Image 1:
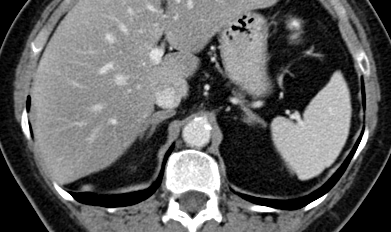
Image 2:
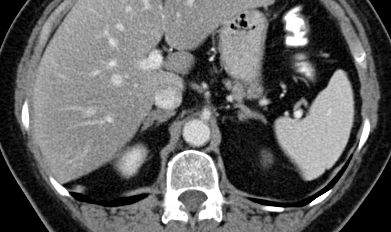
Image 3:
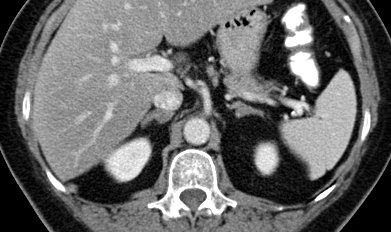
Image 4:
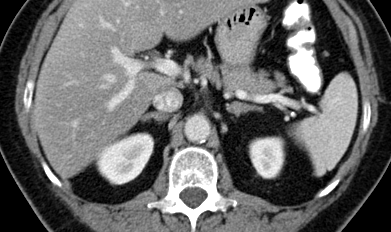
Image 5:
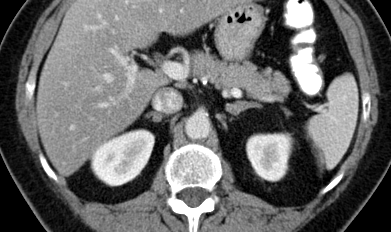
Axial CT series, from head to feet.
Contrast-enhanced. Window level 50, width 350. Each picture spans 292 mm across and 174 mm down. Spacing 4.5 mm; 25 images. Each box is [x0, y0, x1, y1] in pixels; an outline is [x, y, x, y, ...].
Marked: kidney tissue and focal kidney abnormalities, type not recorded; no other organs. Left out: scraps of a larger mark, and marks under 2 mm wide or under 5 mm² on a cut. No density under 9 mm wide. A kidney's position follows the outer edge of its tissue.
The right kidney comes into view on image 2. The left kidney comes into view on image 3. Images 1 to 5: no lesion recorded.
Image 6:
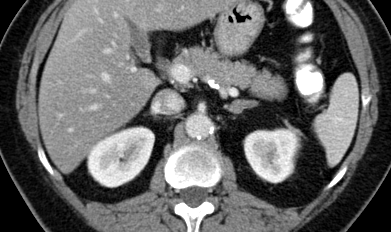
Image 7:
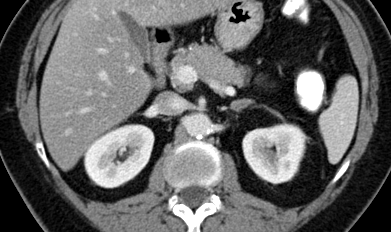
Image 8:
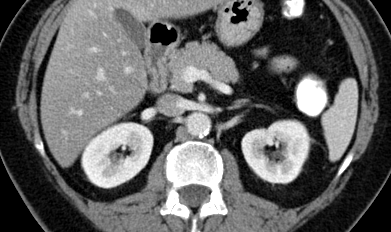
On image 6, right kidney [85, 125, 157, 190] and left kidney [242, 127, 301, 185]. No lesion is marked on images 6 to 8.
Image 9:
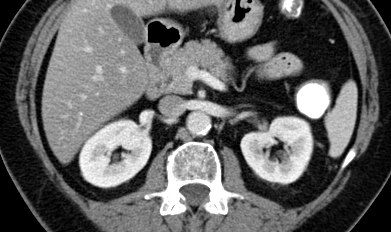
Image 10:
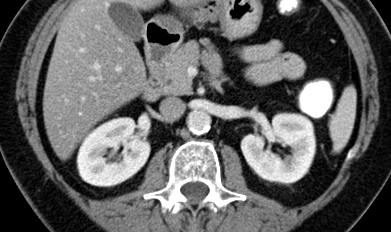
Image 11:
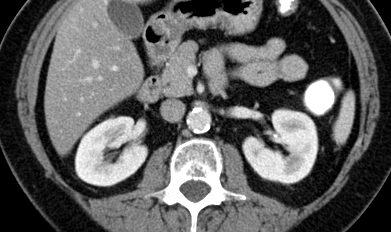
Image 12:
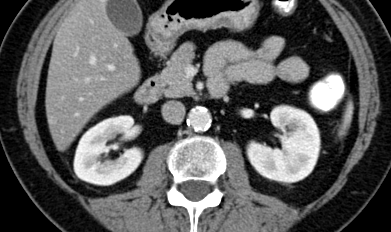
On image 10, right kidney [75, 115, 152, 189] and left kidney [239, 111, 318, 186]. No lesion is marked on images 9 to 12.
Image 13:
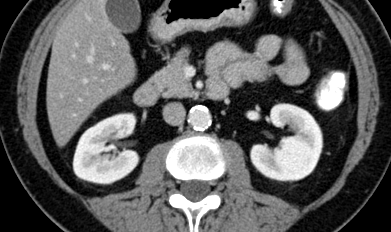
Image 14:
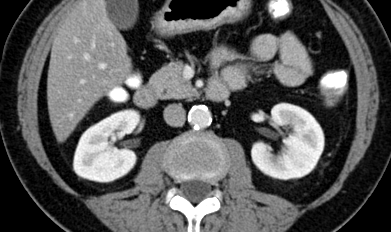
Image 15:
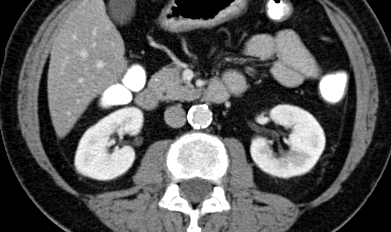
On image 13, right kidney [71, 111, 141, 186] and left kidney [248, 101, 325, 183]. No lesion is marked on images 13 to 15.
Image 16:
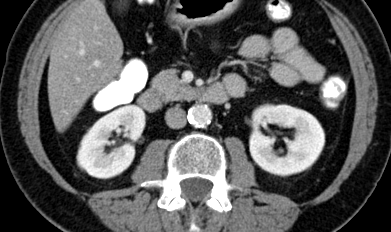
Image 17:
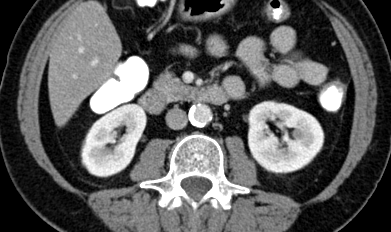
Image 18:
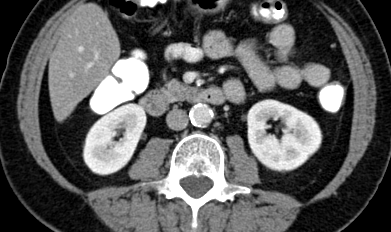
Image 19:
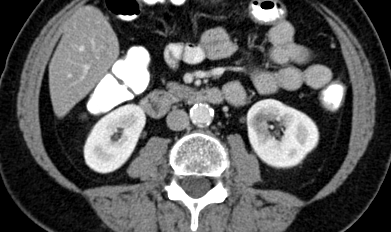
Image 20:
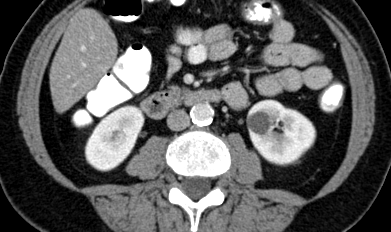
Image 20: right kidney [84, 104, 146, 172] and left kidney outline [264, 100, 275, 100, 286, 108, 289, 108, 302, 114, 308, 118, 314, 126, 316, 134, 313, 144, 297, 160, 291, 163, 275, 164, 269, 162, 259, 153, 252, 143, 248, 128, 252, 131, 261, 135, 268, 130, 271, 123, 269, 117, 265, 112, 257, 111, 248, 116, 250, 109, 254, 104]. Lesion of the left kidney, seen on image 18, [280, 169, 287, 176]; smaller than 5 mm in this plane. A further lesion on the left goes on past image 20.
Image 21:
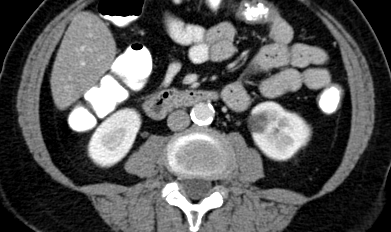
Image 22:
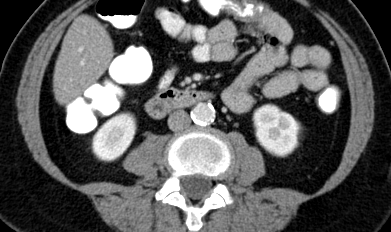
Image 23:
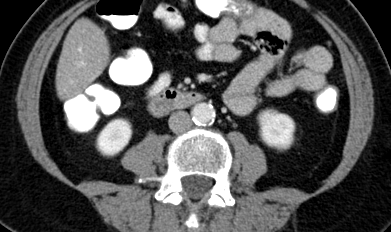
Image 23: right kidney [95, 116, 134, 158] and left kidney [256, 109, 298, 152]. 18 x 18 mm lesion of the left kidney, medial lower pole, seen from image 19 to 21; on image 20 it is at [245, 110, 272, 136]; mean about 15 HU, close to water in density.
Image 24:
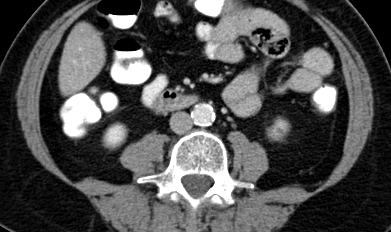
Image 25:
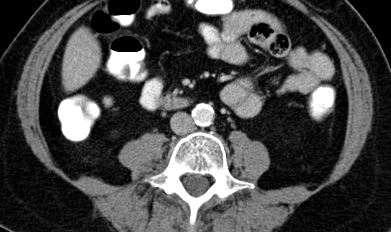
Lesion of the left kidney, lower pole, 6 x 5 mm, seen on image 24, [276, 128, 284, 134]. Left kidney: last seen on image 24. Right kidney: last seen on image 24.
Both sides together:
The right kidney measures about 11 cm from pole to pole (tissue volume about 140 mL), with no marked lesions.
Left kidney: about 10.5 cm long, about 140 mL of kidney tissue, three marked lesions.